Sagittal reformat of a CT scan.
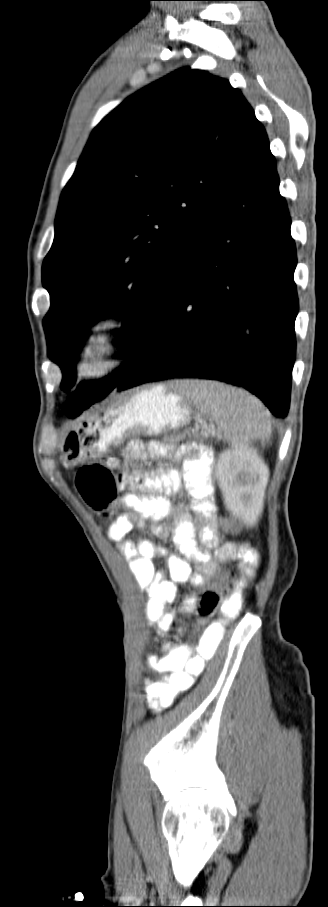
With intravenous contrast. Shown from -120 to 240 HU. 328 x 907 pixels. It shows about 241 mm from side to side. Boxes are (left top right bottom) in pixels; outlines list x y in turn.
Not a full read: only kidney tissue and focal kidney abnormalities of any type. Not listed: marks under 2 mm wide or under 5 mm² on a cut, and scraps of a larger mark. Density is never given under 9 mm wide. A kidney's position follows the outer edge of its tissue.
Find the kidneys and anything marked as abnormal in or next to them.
The left renal parenchyma is at (213 443 271 533).
The left kidney shows no marked focal lesion here.